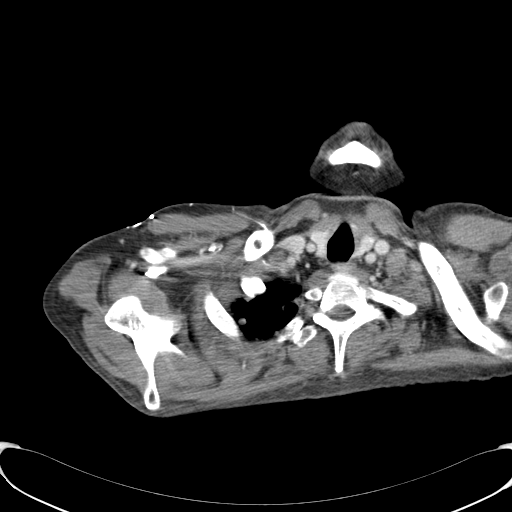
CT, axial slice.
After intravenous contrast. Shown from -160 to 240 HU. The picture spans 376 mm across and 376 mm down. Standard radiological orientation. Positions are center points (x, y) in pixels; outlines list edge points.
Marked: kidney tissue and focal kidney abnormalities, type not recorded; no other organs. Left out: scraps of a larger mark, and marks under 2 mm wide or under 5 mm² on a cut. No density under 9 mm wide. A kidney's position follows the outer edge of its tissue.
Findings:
This slice is about 25 cm above the level of the kidneys and shows no kidney.